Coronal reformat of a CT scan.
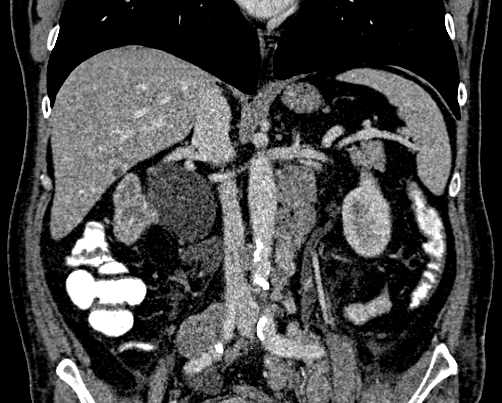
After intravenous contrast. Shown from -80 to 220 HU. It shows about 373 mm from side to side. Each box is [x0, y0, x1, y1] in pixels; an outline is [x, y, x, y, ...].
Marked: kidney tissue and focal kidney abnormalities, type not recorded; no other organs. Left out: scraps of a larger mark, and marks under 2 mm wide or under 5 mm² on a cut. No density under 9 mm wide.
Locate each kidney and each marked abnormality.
Right kidney tissue: outline [128, 174, 134, 174, 139, 178, 145, 201, 153, 212, 154, 218, 135, 242, 130, 245, 125, 245, 116, 236, 114, 231, 115, 204, 113, 198, 114, 191, 118, 183, 124, 176]. Left kidney tissue: outline [364, 172, 372, 173, 378, 180, 382, 194, 389, 203, 390, 215, 392, 217, 392, 233, 386, 249, 380, 255, 373, 257, 360, 256, 356, 253, 348, 243, 344, 235, 343, 228, 343, 200, 348, 193, 359, 185, 361, 182, 361, 175].
No focal abnormality is marked in either kidney on this image.